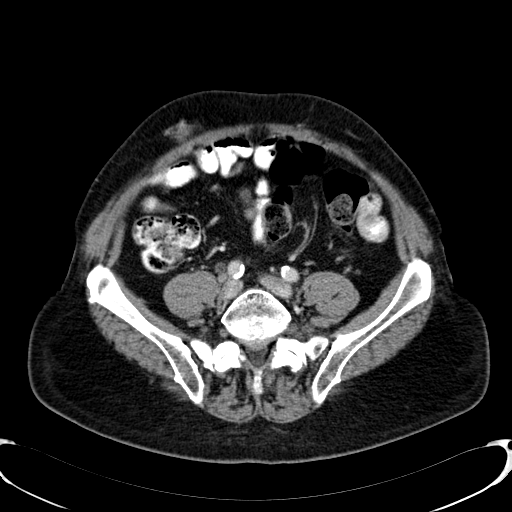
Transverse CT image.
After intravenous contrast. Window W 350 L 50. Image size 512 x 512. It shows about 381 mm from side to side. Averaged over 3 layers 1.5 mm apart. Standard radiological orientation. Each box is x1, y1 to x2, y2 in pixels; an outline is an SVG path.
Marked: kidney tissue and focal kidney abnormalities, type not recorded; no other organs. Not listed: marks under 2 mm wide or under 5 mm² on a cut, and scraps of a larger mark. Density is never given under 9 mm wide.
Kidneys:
The slice lies below the level of the kidneys, by about 6 cm; no kidney tissue is cut.